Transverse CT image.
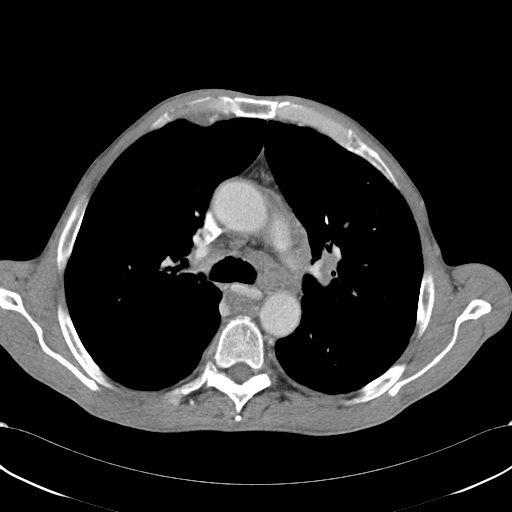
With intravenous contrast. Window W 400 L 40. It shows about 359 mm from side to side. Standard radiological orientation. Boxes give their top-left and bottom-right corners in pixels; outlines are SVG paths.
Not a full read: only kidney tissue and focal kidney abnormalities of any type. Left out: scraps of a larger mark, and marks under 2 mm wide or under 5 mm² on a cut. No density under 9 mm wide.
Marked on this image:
The slice lies above the level of the kidney, by roughly 21 cm; no kidney tissue is cut.